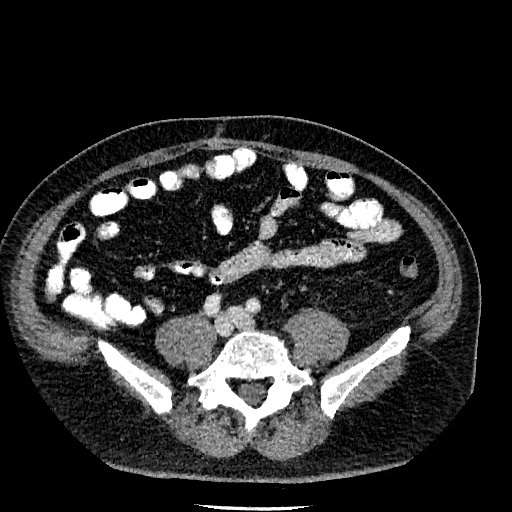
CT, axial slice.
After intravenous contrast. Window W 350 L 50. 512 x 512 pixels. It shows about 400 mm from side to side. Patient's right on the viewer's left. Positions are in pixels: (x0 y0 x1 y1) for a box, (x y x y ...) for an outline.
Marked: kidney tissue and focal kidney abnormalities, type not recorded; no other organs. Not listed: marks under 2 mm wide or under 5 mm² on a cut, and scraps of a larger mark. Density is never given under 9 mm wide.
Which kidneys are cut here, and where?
The slice lies below the level of the kidney, by roughly 3 cm; no kidney tissue is cut.
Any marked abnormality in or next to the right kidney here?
No.
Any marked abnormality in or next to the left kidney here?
No.